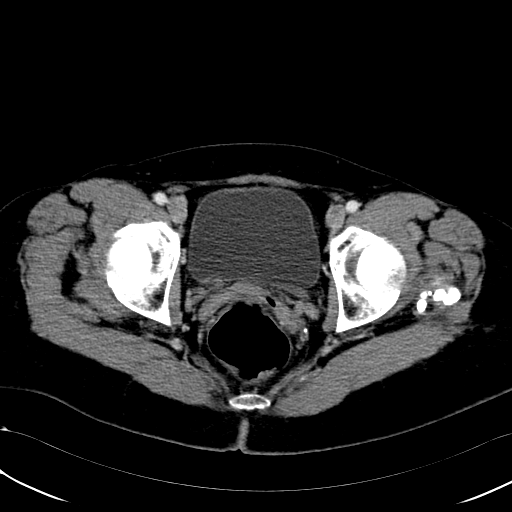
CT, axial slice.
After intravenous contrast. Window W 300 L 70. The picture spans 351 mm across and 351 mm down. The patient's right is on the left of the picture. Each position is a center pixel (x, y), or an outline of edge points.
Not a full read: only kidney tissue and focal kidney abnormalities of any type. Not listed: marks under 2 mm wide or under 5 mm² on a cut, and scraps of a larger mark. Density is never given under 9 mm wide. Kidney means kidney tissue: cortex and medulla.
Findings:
No kidney is on this slice, which lies roughly 16 cm below the level of the kidneys.